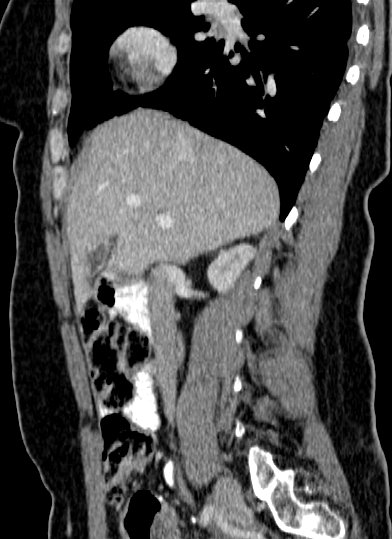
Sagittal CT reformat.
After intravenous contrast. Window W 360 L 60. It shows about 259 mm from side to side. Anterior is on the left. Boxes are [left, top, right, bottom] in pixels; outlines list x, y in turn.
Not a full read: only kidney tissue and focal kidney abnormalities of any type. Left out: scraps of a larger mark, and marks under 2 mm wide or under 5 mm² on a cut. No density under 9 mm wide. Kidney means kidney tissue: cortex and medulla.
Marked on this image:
Right kidney tissue: outline [242, 243, 248, 243, 253, 246, 255, 248, 255, 256, 241, 272, 228, 295, 223, 295, 220, 291, 211, 286, 208, 281, 208, 268, 215, 257, 222, 254, 230, 248, 233, 248].
No focal lesion is recorded in the right kidney on this cut.